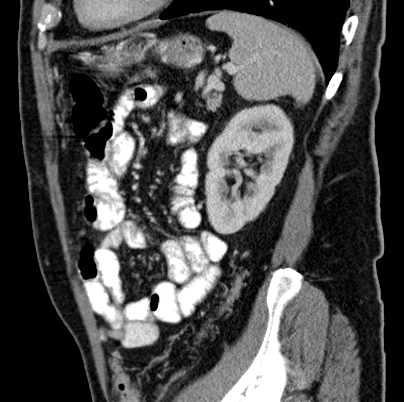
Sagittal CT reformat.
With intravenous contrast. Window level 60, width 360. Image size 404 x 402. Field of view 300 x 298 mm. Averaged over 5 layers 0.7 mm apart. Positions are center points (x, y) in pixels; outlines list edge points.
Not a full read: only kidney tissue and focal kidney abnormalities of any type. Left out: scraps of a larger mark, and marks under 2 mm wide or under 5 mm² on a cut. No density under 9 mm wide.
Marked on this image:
Left kidney tissue: outline (259, 106) (279, 108) (286, 113) (287, 119) (291, 123) (293, 129) (293, 148) (290, 152) (288, 165) (283, 173) (283, 177) (266, 206) (253, 220) (245, 224) (239, 231) (231, 235) (222, 235) (217, 232) (211, 221) (209, 220) (207, 212) (208, 207) (205, 195) (205, 187) (206, 178) (209, 172) (208, 159) (210, 150) (214, 141) (240, 111) (247, 108).
The left kidney shows no marked abnormality here.